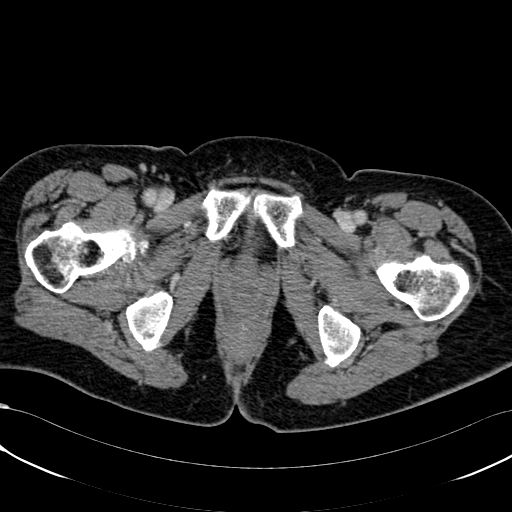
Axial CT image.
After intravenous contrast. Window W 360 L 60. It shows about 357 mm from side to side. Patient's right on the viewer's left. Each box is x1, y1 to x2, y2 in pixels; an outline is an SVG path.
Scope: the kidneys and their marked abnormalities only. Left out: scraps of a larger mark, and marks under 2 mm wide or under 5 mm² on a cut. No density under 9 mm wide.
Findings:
No kidney is on this slice, which lies roughly 16 cm below the level of the kidneys.